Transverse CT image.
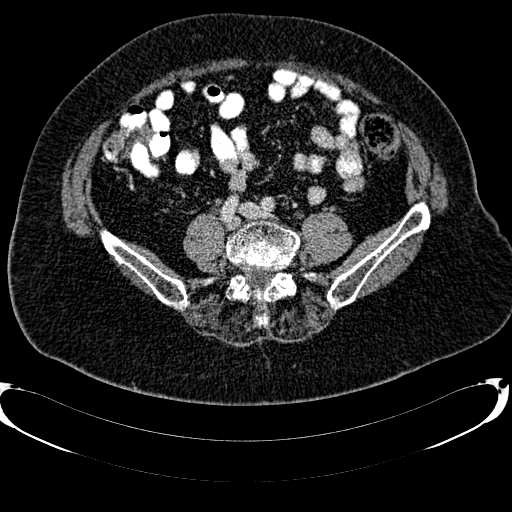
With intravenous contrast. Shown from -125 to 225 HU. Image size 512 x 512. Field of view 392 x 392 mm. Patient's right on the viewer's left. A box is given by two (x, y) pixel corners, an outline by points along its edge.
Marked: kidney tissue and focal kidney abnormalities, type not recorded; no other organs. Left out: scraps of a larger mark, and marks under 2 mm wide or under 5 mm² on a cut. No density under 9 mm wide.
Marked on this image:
This slice is about 3 cm below the level of the kidneys and shows no kidney.